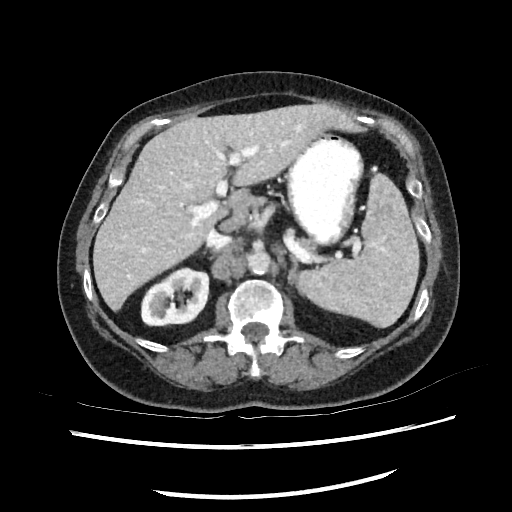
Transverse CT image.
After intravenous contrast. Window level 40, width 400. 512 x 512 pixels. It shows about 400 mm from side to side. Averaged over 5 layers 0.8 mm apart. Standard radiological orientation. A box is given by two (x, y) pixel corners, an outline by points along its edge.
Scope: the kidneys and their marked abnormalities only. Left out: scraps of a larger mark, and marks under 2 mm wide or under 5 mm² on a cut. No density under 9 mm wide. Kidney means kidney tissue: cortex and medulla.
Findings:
Right kidney (140, 267)-(211, 328). The left kidney is not seen on this cut.
Abnormality of the right kidney, posterolateral part, 7 x 7 mm, at (156, 309)-(167, 320).